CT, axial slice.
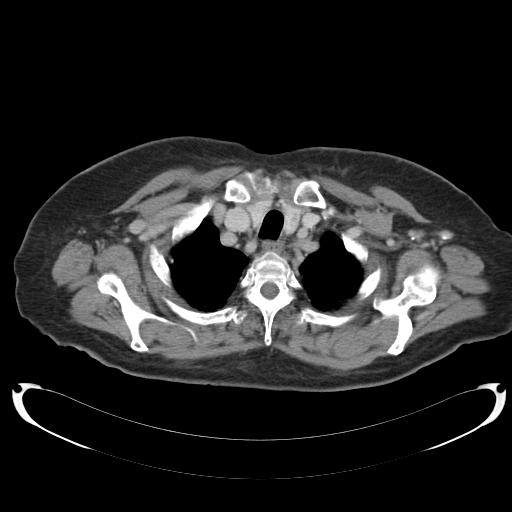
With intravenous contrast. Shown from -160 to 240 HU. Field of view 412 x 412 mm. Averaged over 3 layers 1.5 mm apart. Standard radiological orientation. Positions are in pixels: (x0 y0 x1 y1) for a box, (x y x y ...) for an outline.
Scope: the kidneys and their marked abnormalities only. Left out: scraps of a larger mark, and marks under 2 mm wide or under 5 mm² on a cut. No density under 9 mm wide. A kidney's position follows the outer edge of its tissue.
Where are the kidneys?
This slice is roughly 23 cm above the level of the kidneys and shows no kidney.
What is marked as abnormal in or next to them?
None.